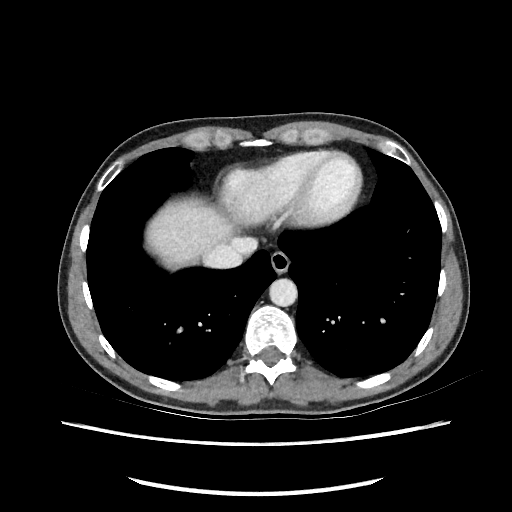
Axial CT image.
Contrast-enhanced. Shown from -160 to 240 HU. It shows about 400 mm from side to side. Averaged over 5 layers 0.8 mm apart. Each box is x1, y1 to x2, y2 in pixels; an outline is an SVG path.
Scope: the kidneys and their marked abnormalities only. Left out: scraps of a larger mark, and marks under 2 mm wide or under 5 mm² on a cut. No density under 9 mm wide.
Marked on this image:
This slice is about 6 cm above the level of the kidneys and shows no kidney.